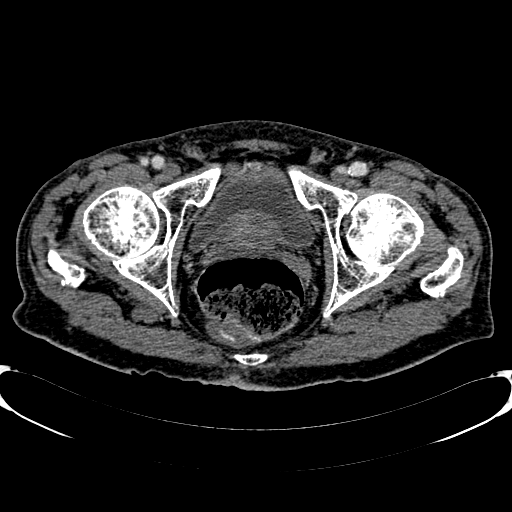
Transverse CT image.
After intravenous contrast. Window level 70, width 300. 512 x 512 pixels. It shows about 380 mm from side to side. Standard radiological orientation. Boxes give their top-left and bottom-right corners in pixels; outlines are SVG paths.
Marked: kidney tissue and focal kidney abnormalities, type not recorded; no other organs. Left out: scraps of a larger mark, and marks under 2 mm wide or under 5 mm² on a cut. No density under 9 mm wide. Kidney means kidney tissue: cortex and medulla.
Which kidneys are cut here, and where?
This slice is roughly 20 cm below the level of the kidneys and shows no kidney.
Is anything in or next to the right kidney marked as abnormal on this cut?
No.
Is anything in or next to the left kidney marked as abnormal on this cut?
No.